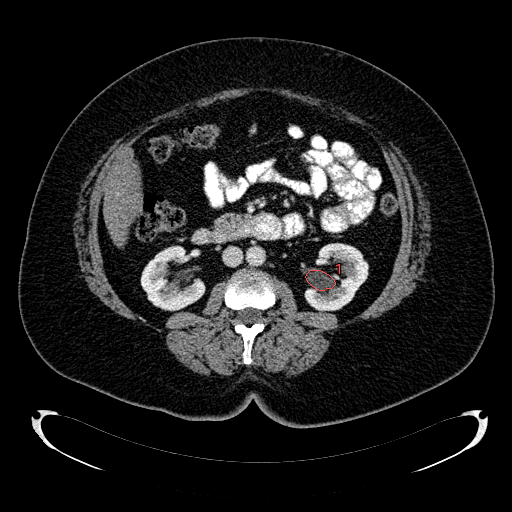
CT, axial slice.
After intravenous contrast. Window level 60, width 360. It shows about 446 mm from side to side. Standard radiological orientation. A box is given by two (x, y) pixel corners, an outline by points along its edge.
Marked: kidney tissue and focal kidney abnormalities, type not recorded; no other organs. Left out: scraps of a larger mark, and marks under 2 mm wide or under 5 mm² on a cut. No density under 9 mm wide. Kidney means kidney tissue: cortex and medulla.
The right renal parenchyma is at (139, 245)-(206, 312), cut through its middle third. Left kidney tissue: outline (332, 243) (343, 243) (354, 247) (360, 251) (365, 261) (369, 265) (369, 273) (367, 274) (367, 278) (363, 285) (356, 291) (354, 298) (344, 307) (335, 311) (317, 310) (313, 308) (307, 301) (307, 299) (305, 298) (305, 292) (308, 289) (316, 289) (318, 293) (325, 295) (329, 291) (338, 287) (341, 284) (342, 280) (347, 277) (342, 263) (335, 262) (332, 258) (319, 258) (319, 250); the slice crosses its middle third.
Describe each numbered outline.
1. Marked area at the sinus of the left kidney, possibly part of the collecting system rather than a lesion; mean about 5 HU, close to water in density, hypodense to the adjacent parenchyma (80 HU).
Marked but not outlined on the picture:
6 x 5 mm focal lesion of the right kidney, anterolateral part, at (154, 261)-(162, 269).